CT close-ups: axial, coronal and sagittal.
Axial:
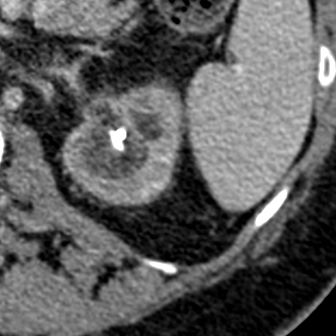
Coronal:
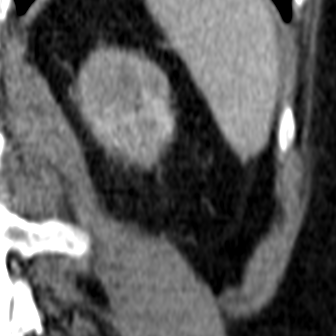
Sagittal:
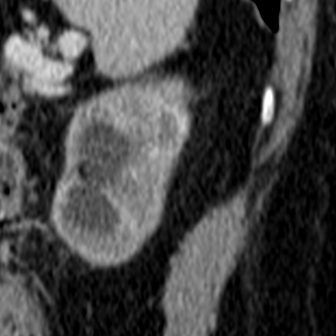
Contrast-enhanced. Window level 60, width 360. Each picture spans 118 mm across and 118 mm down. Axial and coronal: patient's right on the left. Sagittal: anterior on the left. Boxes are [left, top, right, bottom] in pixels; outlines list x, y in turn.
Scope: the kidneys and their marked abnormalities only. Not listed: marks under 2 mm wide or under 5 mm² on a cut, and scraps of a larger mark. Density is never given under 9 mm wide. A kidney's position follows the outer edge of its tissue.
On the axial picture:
Left kidney [60, 84, 185, 207]; the slice crosses its upper pole.
No focal abnormality is marked in the left kidney on this image.
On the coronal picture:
The left renal parenchyma is at [75, 45, 176, 163].
The left kidney shows no marked focal abnormality here.
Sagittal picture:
Left kidney [48, 75, 192, 270].
The left kidney shows no marked focal abnormality here.